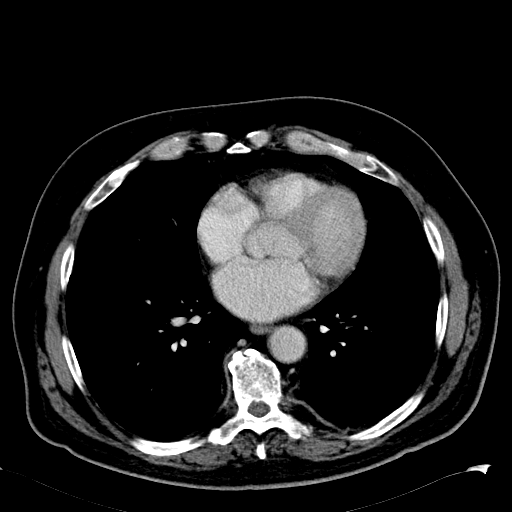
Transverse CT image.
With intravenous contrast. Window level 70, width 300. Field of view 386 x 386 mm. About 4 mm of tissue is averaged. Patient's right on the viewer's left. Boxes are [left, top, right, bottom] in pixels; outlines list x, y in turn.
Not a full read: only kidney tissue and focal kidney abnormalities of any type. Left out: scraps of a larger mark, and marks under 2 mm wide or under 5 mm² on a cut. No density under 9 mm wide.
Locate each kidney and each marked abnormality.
This slice is about 13 cm above the level of the kidney and shows no kidney.